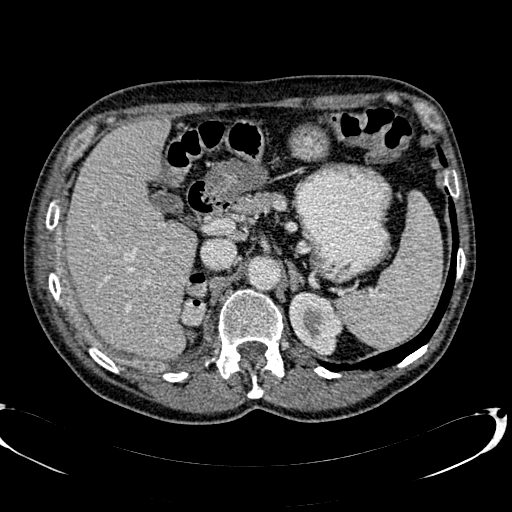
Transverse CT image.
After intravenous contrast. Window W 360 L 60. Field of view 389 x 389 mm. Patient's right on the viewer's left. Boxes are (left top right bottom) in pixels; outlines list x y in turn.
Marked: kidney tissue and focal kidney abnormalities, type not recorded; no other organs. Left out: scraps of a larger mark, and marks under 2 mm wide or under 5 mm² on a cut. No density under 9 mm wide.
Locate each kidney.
The right kidney is not seen on this cut. Left kidney tissue: outline (300 294 315 294 324 297 325 299 328 299 330 303 333 305 338 318 341 320 342 330 337 337 336 350 332 355 320 355 311 347 305 345 297 337 294 329 292 328 290 319 290 305 294 297), cut through its upper pole.
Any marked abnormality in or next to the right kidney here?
No.
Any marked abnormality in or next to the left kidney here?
None to list on this cut.